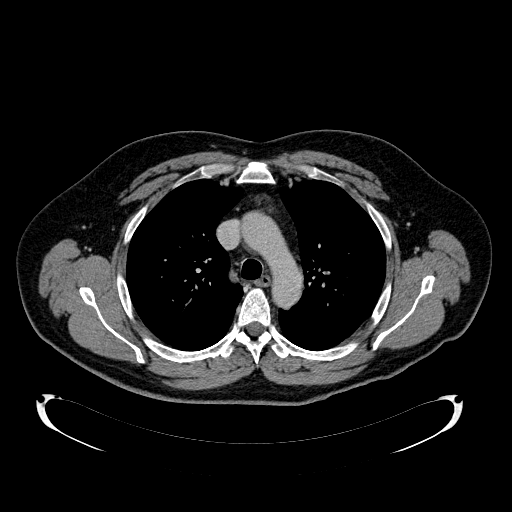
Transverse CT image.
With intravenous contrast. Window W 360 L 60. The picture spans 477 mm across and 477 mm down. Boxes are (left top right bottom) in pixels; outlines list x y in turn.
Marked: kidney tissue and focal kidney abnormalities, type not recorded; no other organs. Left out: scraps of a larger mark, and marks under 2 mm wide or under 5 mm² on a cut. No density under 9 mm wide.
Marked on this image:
This slice is roughly 19 cm above the level of the kidneys and shows no kidney.